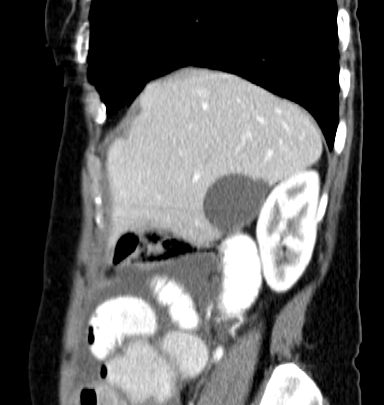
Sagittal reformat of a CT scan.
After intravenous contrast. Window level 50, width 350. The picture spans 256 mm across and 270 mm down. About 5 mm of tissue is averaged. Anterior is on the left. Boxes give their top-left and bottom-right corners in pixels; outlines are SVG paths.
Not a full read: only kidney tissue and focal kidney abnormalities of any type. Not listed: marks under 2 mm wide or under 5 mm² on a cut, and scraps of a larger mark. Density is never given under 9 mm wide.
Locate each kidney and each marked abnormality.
Right kidney tissue: x1=255 y1=168 x2=321 y2=294.
No lesion is recorded in the right kidney on this cut.